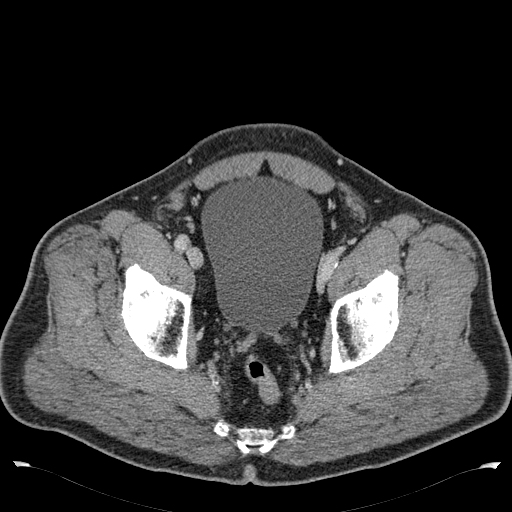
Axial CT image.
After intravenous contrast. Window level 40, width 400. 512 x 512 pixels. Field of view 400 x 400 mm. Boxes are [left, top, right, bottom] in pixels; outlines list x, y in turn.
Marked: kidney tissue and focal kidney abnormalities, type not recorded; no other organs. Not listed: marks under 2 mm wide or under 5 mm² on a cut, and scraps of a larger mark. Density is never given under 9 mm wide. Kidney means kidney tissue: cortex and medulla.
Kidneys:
This slice is about 15 cm below the level of the kidneys and shows no kidney.